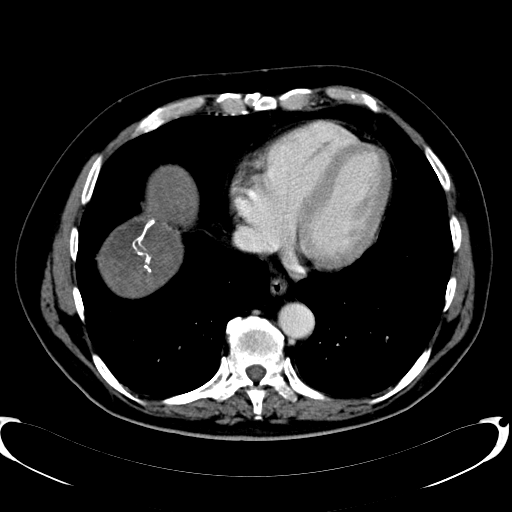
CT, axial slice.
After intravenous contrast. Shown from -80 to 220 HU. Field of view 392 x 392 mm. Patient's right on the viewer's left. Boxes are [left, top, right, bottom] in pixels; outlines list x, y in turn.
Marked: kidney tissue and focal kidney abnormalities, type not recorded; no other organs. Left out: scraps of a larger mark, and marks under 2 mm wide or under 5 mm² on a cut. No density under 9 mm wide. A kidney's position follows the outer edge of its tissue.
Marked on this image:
The slice lies above the level of the kidneys, by about 7 cm; no kidney tissue is cut.